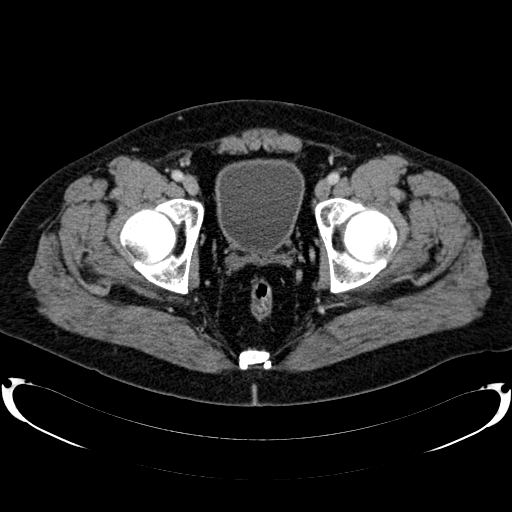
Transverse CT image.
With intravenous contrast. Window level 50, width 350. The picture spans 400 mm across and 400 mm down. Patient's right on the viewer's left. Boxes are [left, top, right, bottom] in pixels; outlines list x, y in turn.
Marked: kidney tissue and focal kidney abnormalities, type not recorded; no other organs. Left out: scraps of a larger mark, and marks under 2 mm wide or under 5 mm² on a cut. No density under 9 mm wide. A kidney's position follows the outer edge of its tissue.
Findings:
The slice lies below the level of the kidneys, by about 18 cm; no kidney tissue is cut.